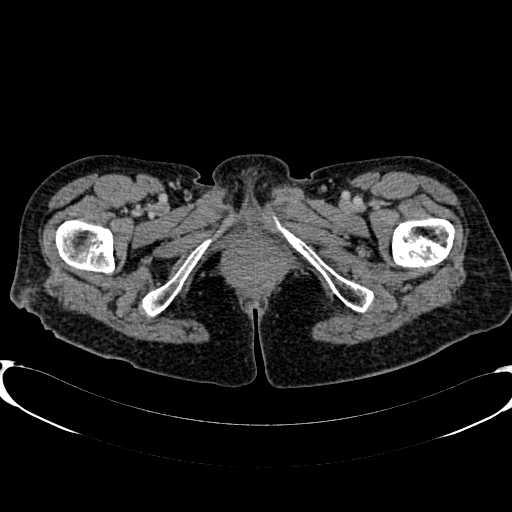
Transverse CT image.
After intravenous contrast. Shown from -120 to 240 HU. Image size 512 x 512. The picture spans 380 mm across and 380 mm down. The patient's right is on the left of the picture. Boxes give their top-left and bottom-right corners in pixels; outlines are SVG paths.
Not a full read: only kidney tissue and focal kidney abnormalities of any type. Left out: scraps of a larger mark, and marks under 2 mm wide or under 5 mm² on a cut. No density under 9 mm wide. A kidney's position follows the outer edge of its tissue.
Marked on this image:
No kidney is on this slice, which lies about 20 cm below the level of the kidneys.